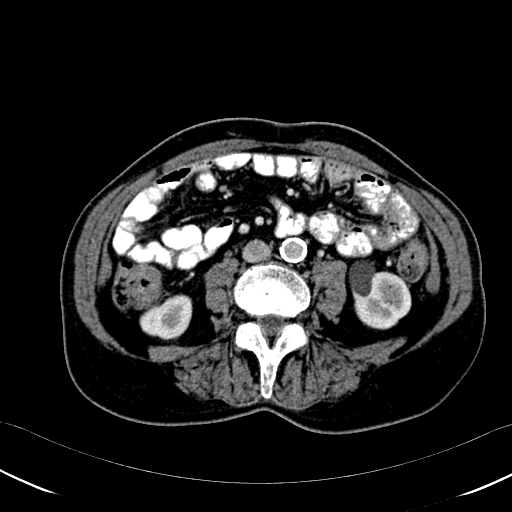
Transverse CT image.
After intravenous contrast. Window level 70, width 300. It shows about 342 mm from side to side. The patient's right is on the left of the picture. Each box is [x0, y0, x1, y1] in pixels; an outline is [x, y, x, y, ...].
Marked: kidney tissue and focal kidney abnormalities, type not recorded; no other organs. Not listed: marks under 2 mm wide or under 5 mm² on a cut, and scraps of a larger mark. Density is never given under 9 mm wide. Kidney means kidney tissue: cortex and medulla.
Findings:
Right kidney tissue: [139, 291, 195, 340], cut through its lower pole. Left kidney tissue: outline [375, 270, 397, 275, 404, 280, 409, 288, 412, 299, 411, 307, 407, 314, 392, 327, 384, 329, 371, 327, 361, 320, 358, 315, 357, 308, 352, 295, 352, 290, 358, 295, 363, 297, 369, 294, 371, 291, 371, 277]; the slice crosses its lower pole.
24 x 18 mm abnormality of the left kidney, anteromedial part, at [348, 260, 376, 298]; average density 10 HU, close to water in density.
No abnormality is recorded in the right kidney on this cut.